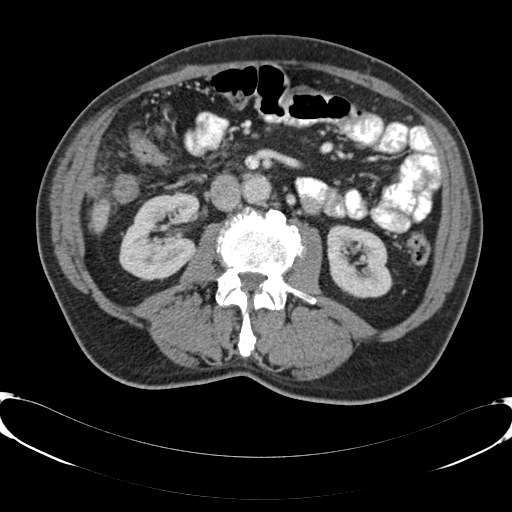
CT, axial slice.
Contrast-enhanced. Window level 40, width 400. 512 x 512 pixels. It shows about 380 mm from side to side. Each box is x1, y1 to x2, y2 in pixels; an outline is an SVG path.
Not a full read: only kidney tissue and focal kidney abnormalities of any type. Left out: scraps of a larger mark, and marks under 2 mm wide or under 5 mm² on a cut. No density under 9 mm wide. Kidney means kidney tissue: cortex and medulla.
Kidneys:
Right kidney tissue: outline M180 193L193 195L198 199L199 208L194 220L191 222H170L168 219L164 218L157 224L156 228L150 234V237L156 243L170 242L174 239H179L181 237L188 238L196 246L195 254L182 269L161 279L139 278L128 272L120 264V246L123 243L126 232L134 224L141 207L148 200L154 197L160 195H174Z; the slice crosses its interpolar region. Left kidney tissue: outline M336 225L351 226L354 228L364 229L365 231L372 232L371 233L375 234L379 240L384 244L388 254L386 268L389 270L392 280V286L387 292L376 298H362L350 295L335 282L331 274V263L328 251V232L331 227H334Z.
The left kidney shows no marked abnormality here.